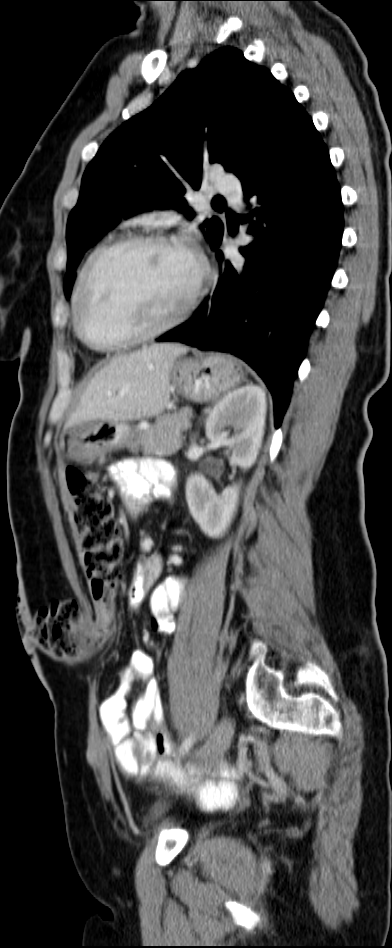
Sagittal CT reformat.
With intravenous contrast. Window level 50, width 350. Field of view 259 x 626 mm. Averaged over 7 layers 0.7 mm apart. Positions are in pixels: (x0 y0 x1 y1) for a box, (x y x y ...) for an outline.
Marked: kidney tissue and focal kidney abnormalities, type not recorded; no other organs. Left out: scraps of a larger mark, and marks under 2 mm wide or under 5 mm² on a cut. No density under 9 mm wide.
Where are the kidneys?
Left kidney tissue: in two parts, outline (194 473 201 476 205 486 205 490 214 497 219 496 228 486 235 484 239 487 239 500 237 504 236 516 231 525 222 536 216 538 208 536 202 528 195 522 191 514 186 498 186 485 191 475) and outline (246 384 256 384 265 393 266 412 262 446 253 465 249 469 243 470 236 466 233 462 231 458 232 447 230 445 211 443 209 441 206 434 205 425 211 410 216 404 225 396).
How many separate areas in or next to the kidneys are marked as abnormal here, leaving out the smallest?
None.
The left kidney shows no marked lesion here.